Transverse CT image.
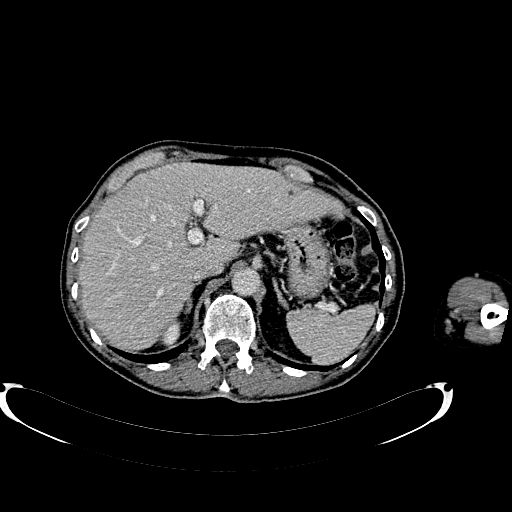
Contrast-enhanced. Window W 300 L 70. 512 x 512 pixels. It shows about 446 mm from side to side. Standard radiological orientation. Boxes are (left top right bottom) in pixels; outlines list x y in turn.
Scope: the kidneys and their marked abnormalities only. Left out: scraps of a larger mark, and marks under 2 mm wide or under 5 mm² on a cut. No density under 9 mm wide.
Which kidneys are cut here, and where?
Right kidney tissue: outline (173 323 179 324 180 336 178 338 178 342 173 346 163 345 162 344 162 335 168 329 169 326), at the level of its upper pole. This cut lies at the very end of the left kidney.
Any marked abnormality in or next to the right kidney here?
No. No abnormality is recorded in the right kidney on this cut.
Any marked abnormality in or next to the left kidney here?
No.